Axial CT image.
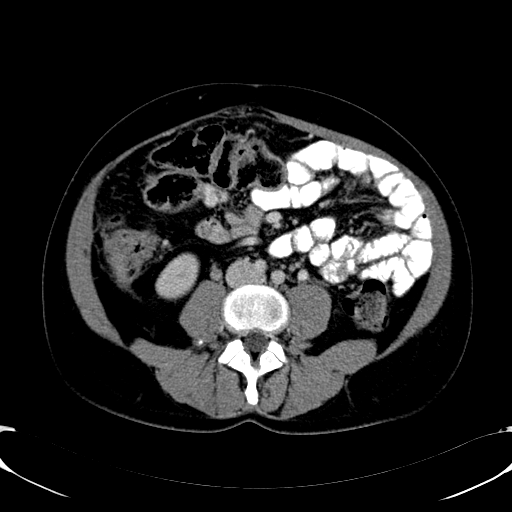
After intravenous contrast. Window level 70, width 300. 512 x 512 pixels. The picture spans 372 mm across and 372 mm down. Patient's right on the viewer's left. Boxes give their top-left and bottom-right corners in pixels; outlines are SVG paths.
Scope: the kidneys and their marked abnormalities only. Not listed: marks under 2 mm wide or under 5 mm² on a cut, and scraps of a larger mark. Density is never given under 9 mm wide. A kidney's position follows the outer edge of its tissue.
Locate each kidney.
Right kidney tissue: outline M187 252L196 254L199 260L200 274L197 284L189 293L182 298L165 300L157 295L155 292V284L159 273L170 260Z, cut through its lower third. The left kidney is not seen on this cut.
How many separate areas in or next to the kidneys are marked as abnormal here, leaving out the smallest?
None.
No focal abnormality is marked in the right kidney on this image.